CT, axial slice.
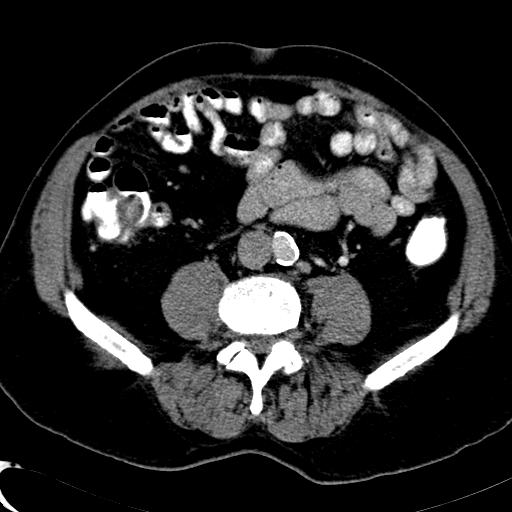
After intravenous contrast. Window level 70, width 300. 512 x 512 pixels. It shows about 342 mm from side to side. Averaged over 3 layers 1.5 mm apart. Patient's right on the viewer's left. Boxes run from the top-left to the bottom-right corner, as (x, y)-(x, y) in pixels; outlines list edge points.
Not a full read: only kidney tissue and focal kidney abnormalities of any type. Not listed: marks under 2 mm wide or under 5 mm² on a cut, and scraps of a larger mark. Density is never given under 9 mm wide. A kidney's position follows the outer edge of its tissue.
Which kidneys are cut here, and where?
The slice lies below the level of the kidneys, by less than 3 cm; no kidney tissue is cut.
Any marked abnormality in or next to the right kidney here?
No.
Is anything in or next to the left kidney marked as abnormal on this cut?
No.